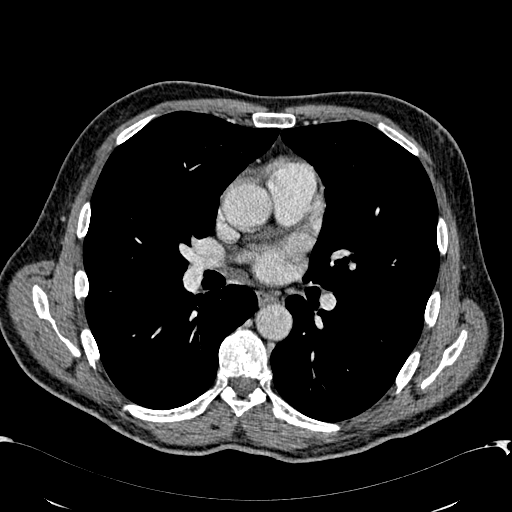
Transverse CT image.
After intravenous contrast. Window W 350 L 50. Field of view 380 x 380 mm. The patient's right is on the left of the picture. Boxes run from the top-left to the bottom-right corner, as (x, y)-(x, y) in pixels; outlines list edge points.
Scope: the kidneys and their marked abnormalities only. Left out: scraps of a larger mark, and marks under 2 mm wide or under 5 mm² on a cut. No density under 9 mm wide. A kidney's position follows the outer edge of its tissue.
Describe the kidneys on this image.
No kidney is on this slice, which lies roughly 12 cm above the level of the kidneys.